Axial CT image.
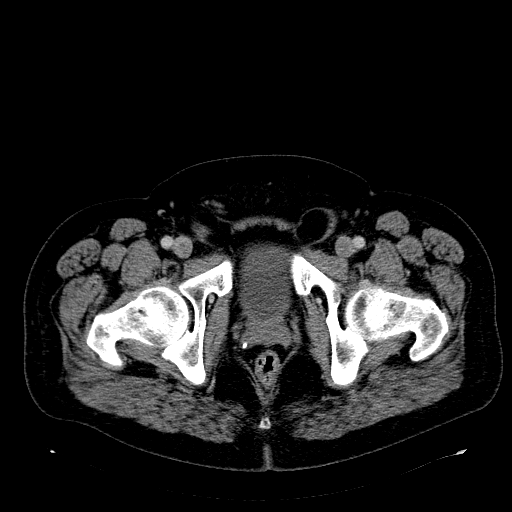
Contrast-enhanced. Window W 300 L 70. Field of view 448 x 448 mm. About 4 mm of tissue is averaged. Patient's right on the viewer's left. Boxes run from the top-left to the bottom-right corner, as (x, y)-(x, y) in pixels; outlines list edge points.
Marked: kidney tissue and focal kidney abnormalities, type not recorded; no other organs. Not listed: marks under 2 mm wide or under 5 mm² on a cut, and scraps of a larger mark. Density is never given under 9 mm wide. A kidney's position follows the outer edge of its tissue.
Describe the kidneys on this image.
No kidney is on this slice, which lies about 23 cm below the level of the kidneys.